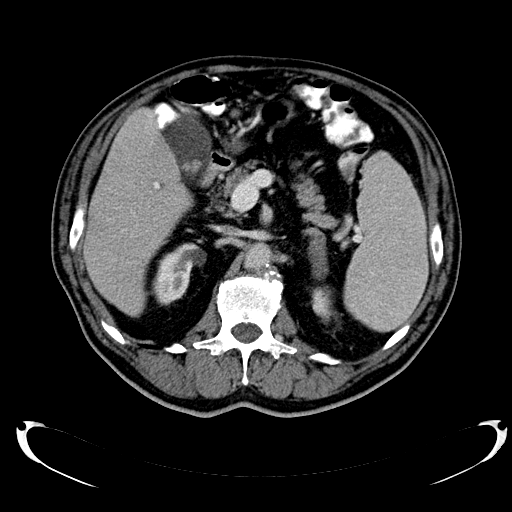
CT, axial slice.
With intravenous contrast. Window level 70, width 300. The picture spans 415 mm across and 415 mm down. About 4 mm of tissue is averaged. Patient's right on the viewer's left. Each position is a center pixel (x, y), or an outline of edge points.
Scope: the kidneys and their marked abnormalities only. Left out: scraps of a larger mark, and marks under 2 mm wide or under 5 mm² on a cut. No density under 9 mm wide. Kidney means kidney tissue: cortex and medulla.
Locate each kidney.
Right kidney tissue: outline (184, 243) (193, 243) (199, 247) (198, 250) (190, 250) (186, 254) (186, 257) (188, 259) (192, 259) (194, 264) (189, 278) (188, 285) (178, 300) (170, 304) (160, 305) (163, 303) (155, 299) (153, 292) (153, 280) (155, 273) (161, 259) (173, 249), cut through its upper pole. Left kidney tissue: outline (318, 287) (328, 292) (329, 299) (331, 300) (332, 316) (329, 318) (329, 320) (327, 322) (324, 322) (313, 311) (312, 307) (312, 292) (313, 290) (317, 289), cut through its upper pole.
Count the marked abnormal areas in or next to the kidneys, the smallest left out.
One.
- The right kidney has a focal abnormality of 17 mm, anteromedial part, at center (196, 257); mean about 10 HU, hypodense to the adjacent parenchyma (95 HU).